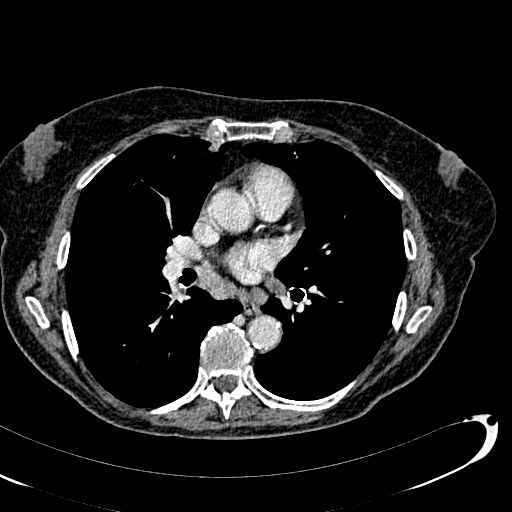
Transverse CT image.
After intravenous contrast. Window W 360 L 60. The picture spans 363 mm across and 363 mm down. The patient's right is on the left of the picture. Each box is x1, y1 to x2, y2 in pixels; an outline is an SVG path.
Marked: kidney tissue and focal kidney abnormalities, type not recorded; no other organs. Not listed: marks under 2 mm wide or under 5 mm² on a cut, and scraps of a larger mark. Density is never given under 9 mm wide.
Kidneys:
The slice lies above the level of the kidneys, by roughly 12 cm; no kidney tissue is cut.